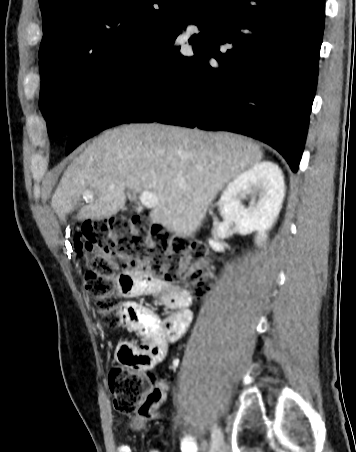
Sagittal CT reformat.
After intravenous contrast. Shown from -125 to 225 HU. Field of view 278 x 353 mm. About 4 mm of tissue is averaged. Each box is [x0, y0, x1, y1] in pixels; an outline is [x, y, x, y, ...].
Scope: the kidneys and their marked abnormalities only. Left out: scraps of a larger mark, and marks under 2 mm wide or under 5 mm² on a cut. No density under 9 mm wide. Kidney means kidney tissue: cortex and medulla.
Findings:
Right kidney [217, 159, 286, 244].
The right kidney shows no marked lesion here.